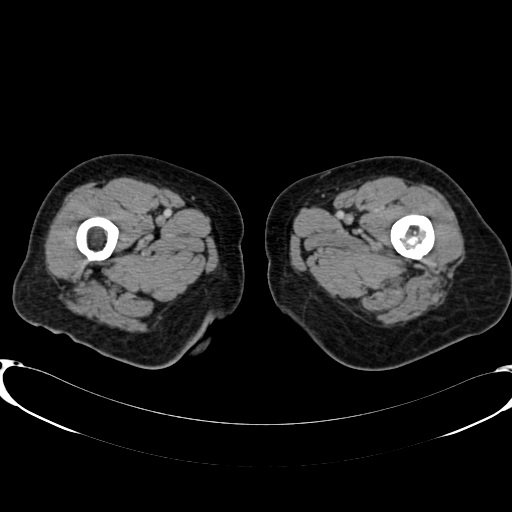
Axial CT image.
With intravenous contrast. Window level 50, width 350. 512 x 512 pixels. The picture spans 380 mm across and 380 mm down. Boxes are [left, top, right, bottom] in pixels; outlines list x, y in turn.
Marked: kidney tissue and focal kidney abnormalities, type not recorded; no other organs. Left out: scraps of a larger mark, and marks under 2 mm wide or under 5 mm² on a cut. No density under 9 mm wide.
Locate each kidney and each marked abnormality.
The slice lies below the level of the kidneys, by about 25 cm; no kidney tissue is cut.